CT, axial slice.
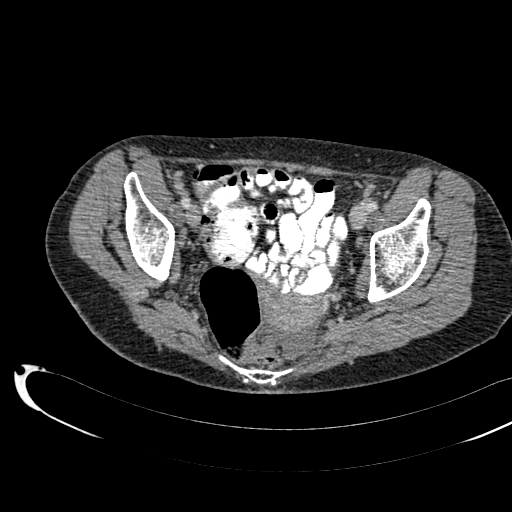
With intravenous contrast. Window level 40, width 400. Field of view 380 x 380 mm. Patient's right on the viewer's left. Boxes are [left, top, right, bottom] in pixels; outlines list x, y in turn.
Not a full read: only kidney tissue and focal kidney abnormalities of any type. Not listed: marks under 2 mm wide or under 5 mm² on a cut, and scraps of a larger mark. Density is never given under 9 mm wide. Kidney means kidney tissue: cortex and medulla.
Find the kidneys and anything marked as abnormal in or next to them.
This slice is roughly 16 cm below the level of the kidneys and shows no kidney.